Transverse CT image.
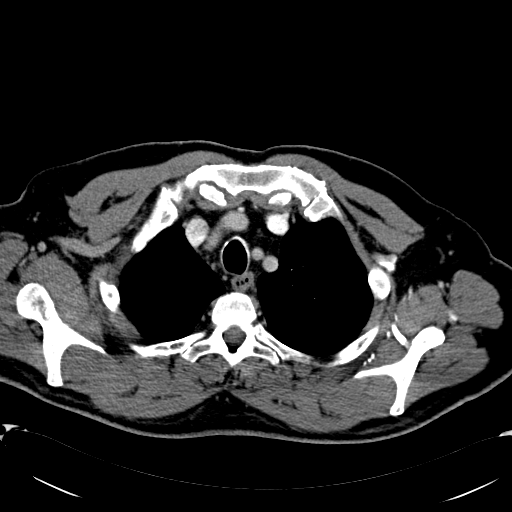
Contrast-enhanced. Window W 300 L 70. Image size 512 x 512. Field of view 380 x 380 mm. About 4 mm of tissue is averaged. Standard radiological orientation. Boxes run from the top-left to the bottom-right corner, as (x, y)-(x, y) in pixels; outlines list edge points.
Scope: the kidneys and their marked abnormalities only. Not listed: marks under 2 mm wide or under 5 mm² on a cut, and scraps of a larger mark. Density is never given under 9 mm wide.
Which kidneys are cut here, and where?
No kidney is on this slice, which lies roughly 25 cm above the level of the kidney.
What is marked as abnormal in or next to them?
None.